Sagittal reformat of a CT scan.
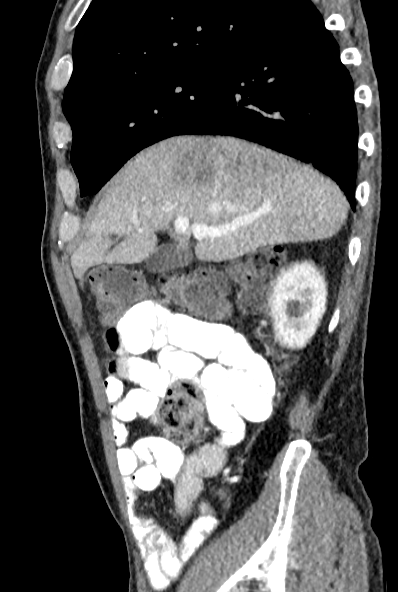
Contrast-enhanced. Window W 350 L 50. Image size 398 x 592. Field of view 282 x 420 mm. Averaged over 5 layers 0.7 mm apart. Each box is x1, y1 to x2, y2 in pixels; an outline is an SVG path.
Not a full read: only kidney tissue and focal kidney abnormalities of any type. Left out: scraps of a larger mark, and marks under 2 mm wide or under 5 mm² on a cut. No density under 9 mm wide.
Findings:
Right kidney tissue: outline M297 263H311L323 276L326 286V301L324 311L317 319V326L315 328L313 336L302 347L290 348L281 342L275 331L273 325L274 317L272 313V300L274 287L278 277Z.
[{"finding": "focal abnormality", "kidney": "right", "size": "16 mm", "density": "mean about 35 HU, darker than the nearby kidney tissue (about 170 HU)", "location": "x1=285 y1=299 x2=308 y2=319"}]